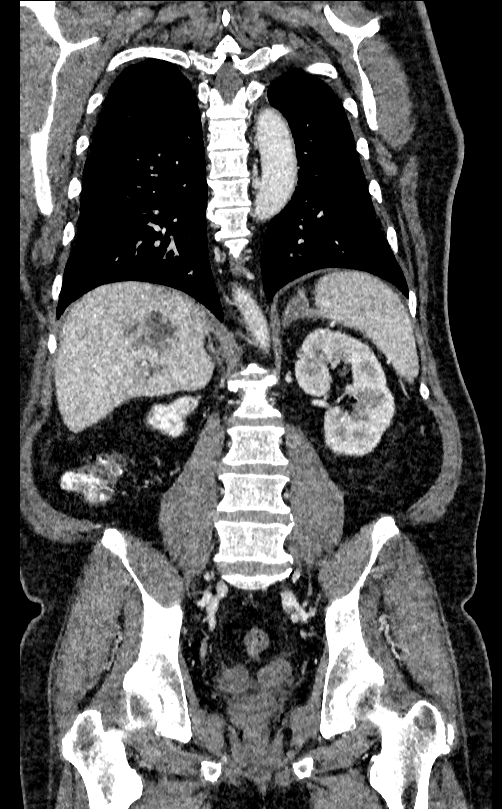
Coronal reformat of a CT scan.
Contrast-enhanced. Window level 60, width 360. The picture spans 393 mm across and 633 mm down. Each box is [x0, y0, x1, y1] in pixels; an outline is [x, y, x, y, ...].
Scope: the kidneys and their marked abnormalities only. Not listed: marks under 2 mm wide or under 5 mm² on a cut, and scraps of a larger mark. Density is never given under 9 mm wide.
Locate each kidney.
There is no right kidney. Left kidney tissue: outline [320, 329, 346, 335, 364, 346, 368, 347, 375, 358, 380, 363, 381, 370, 385, 376, 385, 384, 394, 402, 394, 414, 389, 426, 382, 432, 377, 442, 368, 451, 362, 453, 348, 453, 335, 450, 328, 445, 325, 436, 326, 414, 332, 409, 338, 409, 344, 412, 351, 412, 354, 410, 354, 408, 360, 400, 358, 397, 352, 396, 348, 392, 354, 380, 353, 374, 350, 368, 345, 363, 339, 363, 337, 365, 330, 364, 327, 368, 327, 373, 331, 379, 331, 383, 328, 392, 324, 395, 313, 395, 307, 392, 297, 380, 296, 371, 297, 363, 299, 360, 299, 353, 302, 350, 302, 347, 307, 338, 313, 332].
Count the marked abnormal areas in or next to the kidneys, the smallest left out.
None.
The left kidney shows no marked abnormality here.